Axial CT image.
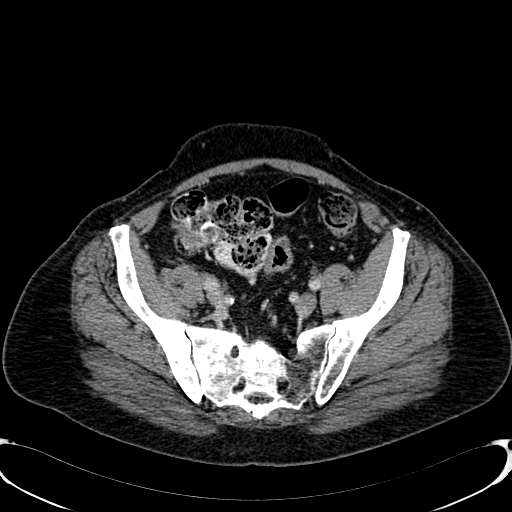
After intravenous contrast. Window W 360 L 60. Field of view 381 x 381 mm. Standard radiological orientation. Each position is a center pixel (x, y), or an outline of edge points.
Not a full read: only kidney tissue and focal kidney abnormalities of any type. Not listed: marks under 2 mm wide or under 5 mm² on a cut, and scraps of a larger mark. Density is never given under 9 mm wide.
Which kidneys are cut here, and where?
This slice is roughly 10 cm below the level of the kidneys and shows no kidney.
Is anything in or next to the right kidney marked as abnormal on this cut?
No.
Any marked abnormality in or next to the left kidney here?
No.